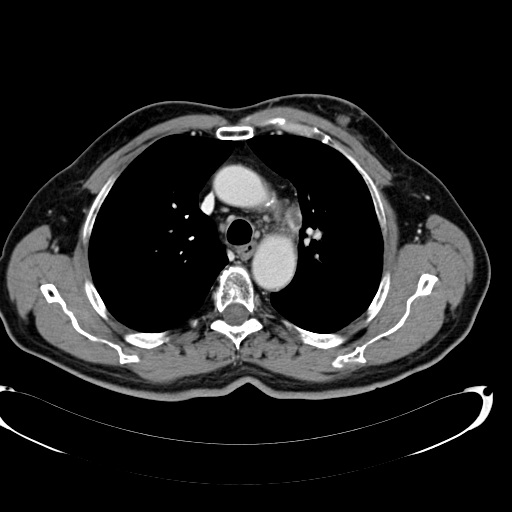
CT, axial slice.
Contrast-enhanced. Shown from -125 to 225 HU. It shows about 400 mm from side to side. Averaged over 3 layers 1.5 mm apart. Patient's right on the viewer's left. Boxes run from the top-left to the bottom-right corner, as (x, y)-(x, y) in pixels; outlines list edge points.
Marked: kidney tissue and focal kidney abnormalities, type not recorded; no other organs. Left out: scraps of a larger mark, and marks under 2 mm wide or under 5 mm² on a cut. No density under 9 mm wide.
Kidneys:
This slice is about 21 cm above the level of the kidney and shows no kidney.